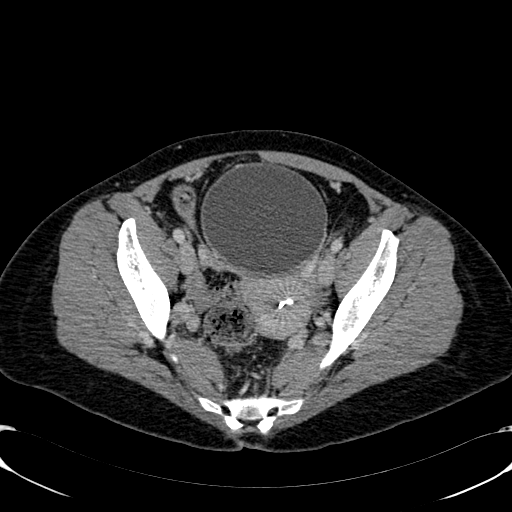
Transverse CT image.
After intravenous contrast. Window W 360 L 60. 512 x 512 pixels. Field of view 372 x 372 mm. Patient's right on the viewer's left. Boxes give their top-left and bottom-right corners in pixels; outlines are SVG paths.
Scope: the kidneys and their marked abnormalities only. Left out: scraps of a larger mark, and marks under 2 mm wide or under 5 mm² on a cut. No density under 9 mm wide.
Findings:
No kidney is on this slice, which lies roughly 10 cm below the level of the kidneys.